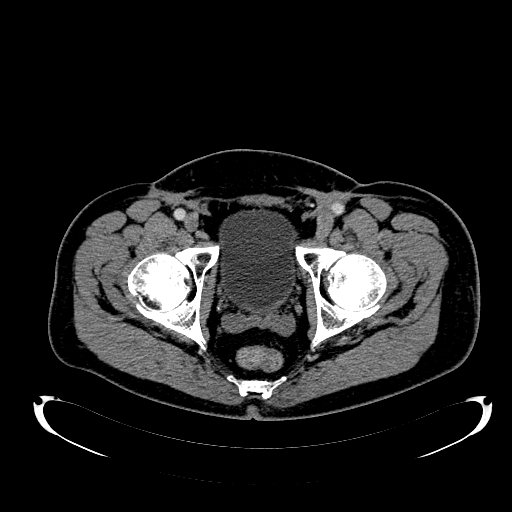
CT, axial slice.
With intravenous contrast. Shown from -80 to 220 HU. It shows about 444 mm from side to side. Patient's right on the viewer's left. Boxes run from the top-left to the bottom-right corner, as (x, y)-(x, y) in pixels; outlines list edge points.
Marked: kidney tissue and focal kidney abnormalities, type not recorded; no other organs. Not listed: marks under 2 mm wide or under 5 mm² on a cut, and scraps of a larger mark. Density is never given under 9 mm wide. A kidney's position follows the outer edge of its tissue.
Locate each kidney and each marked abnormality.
No kidney is on this slice, which lies roughly 17 cm below the level of the kidneys.